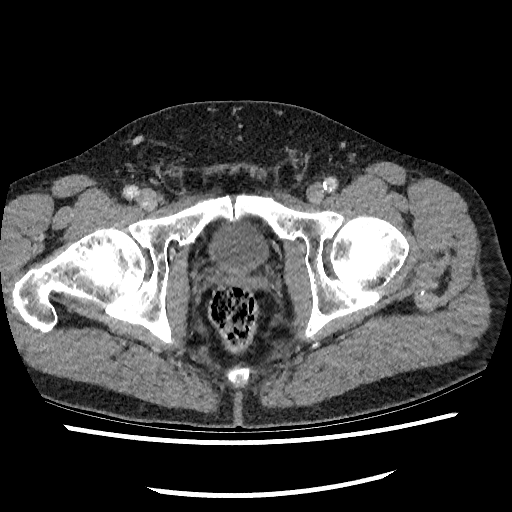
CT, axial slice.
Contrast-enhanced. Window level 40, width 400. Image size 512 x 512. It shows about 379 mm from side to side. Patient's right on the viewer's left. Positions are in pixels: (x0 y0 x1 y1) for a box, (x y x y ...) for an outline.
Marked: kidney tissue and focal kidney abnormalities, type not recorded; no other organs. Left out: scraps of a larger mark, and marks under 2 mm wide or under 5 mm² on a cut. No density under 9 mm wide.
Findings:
No kidney is on this slice, which lies about 19 cm below the level of the kidneys.